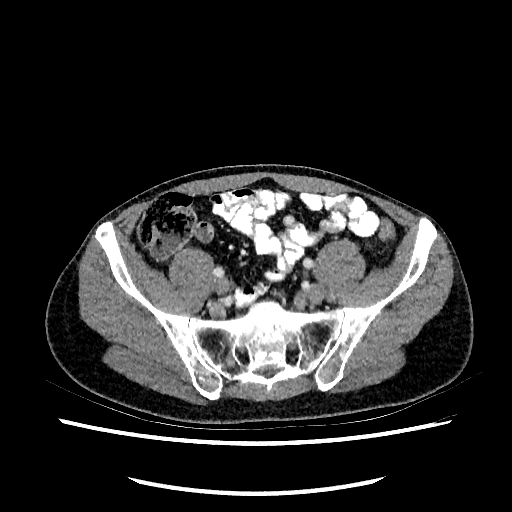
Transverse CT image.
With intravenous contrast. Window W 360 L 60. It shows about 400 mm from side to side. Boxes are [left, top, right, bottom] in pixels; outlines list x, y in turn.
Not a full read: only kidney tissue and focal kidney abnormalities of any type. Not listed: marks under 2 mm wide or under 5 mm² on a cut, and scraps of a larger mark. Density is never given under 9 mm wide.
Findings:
The slice lies below the level of the kidneys, by roughly 9 cm; no kidney tissue is cut.